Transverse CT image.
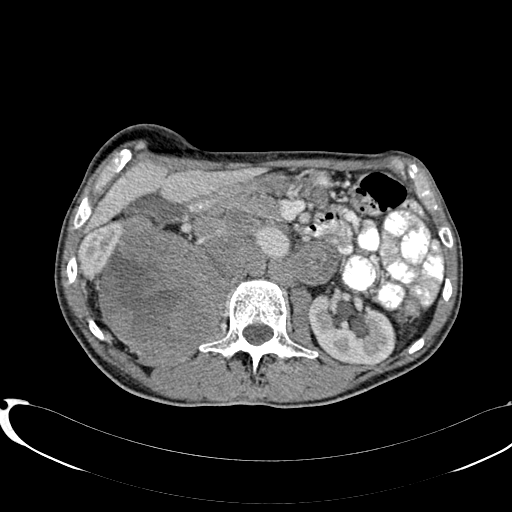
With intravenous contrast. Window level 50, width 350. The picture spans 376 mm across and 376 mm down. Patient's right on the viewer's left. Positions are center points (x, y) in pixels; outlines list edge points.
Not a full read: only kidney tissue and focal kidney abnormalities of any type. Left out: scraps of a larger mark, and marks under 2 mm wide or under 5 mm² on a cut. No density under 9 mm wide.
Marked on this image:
Right kidney tissue: outline (118, 221) (121, 221) (125, 225) (124, 237) (114, 250) (113, 255) (110, 257) (108, 264) (105, 268) (94, 278) (86, 277) (82, 272) (82, 262) (80, 261) (78, 255) (79, 246) (82, 243) (84, 237) (91, 231) (98, 229) (99, 227) (107, 226) (110, 223). Left kidney tissue: outline (322, 296) (327, 297) (331, 301) (331, 313) (336, 325) (342, 331) (353, 333) (360, 337) (363, 336) (366, 333) (366, 328) (362, 321) (366, 310) (376, 309) (384, 314) (390, 320) (393, 327) (395, 336) (395, 349) (393, 353) (386, 360) (374, 365) (367, 366) (356, 366) (348, 364) (329, 355) (319, 345) (310, 322) (310, 310) (312, 303) (316, 298) (318, 299), at the level of its mid portion.
No focal abnormality is marked in either kidney on this image.